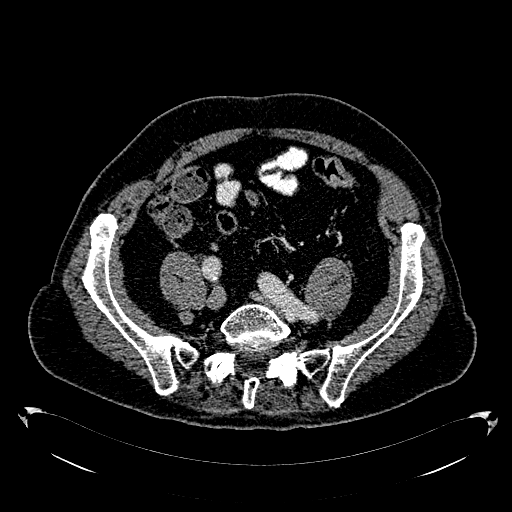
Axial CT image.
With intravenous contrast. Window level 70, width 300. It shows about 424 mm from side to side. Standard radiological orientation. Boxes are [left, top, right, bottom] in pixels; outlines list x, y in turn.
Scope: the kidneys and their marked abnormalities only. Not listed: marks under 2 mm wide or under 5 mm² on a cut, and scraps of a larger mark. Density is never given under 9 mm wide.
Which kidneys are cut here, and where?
No kidney is on this slice, which lies about 6 cm below the level of the kidney.
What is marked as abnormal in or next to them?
None.